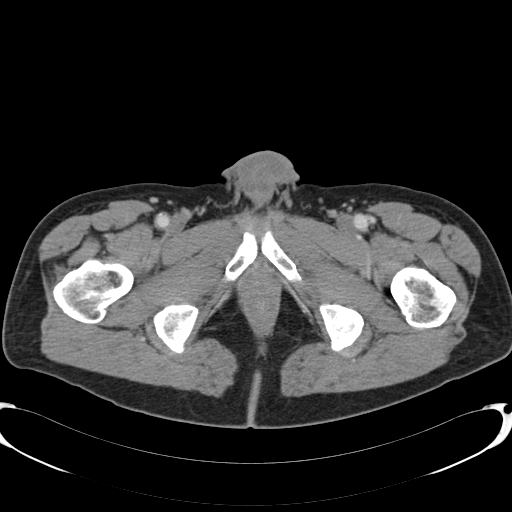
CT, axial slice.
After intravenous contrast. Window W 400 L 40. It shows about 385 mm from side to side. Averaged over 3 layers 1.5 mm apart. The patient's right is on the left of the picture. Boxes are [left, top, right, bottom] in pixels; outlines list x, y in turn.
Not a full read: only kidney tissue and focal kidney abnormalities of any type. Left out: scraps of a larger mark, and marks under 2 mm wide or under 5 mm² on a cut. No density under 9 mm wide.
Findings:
The slice lies below the level of the kidneys, by roughly 20 cm; no kidney tissue is cut.